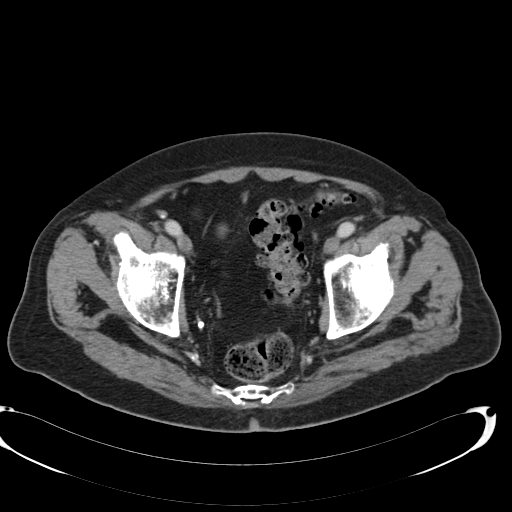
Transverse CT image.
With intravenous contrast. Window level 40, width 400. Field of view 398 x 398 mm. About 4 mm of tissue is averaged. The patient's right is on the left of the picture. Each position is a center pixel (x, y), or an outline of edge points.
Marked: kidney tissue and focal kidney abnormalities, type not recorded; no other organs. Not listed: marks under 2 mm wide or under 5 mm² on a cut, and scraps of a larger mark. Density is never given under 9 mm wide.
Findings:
The slice lies below the level of the kidneys, by roughly 16 cm; no kidney tissue is cut.